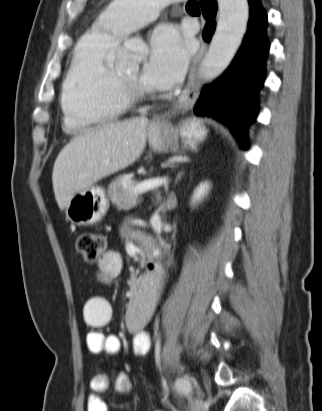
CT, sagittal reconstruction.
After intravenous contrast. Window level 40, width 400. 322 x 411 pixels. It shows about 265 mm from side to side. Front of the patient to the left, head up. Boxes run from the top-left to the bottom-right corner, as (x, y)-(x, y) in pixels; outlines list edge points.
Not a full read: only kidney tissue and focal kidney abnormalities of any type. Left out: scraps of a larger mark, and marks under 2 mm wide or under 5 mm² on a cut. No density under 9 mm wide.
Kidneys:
Left kidney tissue: outline (204, 181) (208, 181) (210, 183) (210, 191) (203, 201) (197, 206) (192, 206) (193, 193) (199, 184).
The left kidney shows no marked focal abnormality here.